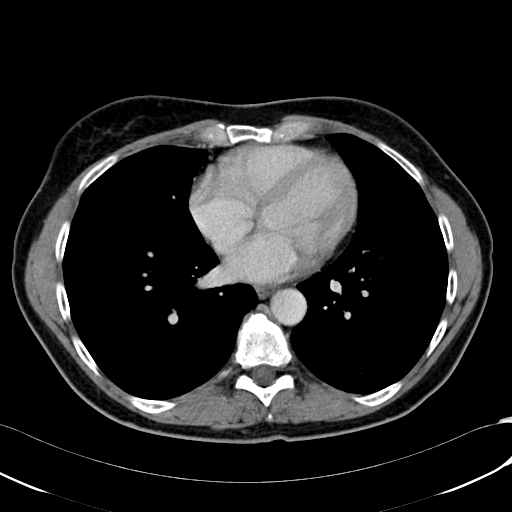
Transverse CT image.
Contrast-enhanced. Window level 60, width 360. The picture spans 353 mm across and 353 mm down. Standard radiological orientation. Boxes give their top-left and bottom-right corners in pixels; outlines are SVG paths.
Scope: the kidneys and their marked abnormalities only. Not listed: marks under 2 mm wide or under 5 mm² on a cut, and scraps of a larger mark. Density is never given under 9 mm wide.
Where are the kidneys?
The slice lies above the level of the kidneys, by about 9 cm; no kidney tissue is cut.
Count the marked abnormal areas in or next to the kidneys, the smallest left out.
None.